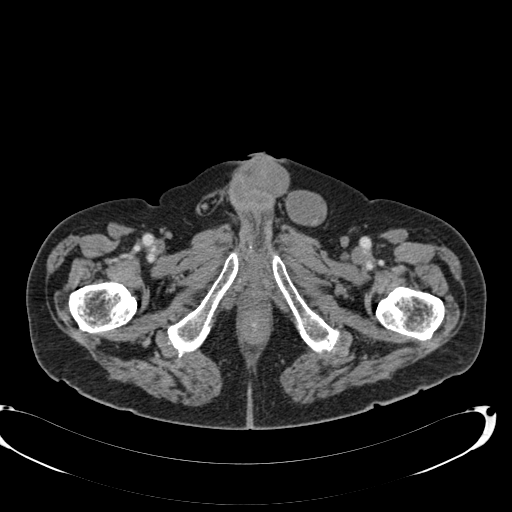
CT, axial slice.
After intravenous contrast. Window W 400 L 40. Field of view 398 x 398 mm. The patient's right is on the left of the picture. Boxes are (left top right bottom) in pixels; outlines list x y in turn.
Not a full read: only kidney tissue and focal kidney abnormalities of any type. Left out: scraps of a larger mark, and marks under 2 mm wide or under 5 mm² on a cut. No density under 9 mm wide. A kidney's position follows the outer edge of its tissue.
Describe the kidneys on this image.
The slice lies below the level of the kidneys, by roughly 24 cm; no kidney tissue is cut.